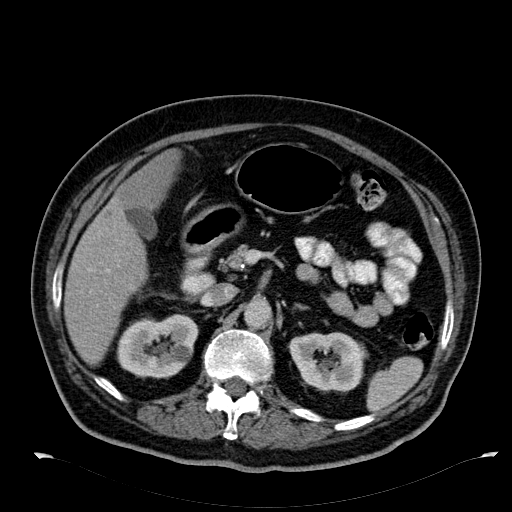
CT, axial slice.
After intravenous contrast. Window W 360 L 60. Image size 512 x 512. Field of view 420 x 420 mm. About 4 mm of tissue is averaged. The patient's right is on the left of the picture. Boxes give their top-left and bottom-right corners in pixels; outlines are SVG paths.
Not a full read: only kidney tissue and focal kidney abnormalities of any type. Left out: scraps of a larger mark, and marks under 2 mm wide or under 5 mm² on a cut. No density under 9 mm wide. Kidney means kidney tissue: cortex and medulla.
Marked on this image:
Right kidney tissue: outline M175 315H184L190 318L195 323L198 329V337L195 341L193 349L187 346L175 345L172 341V338L169 335H163L160 340H155L150 345H147L144 350L148 355L151 356H155L158 358L172 356L177 362L186 363L182 370L172 377L152 378L138 377L136 374L124 369L121 363L119 362L118 347L119 340L122 338L124 332L130 325L142 321L143 319H152L153 321L161 322Z. Left kidney x1=288 y1=331 x2=366 y2=393.
| Finding and side | Description | Size on this cut | Attenuation | Position |
|---|---|---|---|---|
| focal lesion, right kidney | medial part | 18 mm | about 25 HU inside, darker than the nearby kidney tissue (about 90 HU) | outline M175 345L188 346L192 349V356L188 362L180 363L176 362L173 359L171 355V350L172 347Z |